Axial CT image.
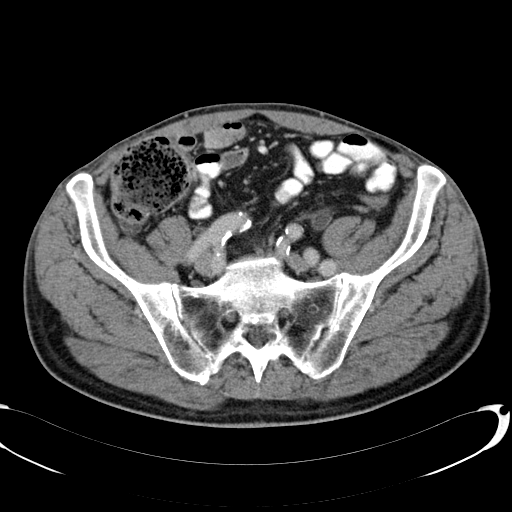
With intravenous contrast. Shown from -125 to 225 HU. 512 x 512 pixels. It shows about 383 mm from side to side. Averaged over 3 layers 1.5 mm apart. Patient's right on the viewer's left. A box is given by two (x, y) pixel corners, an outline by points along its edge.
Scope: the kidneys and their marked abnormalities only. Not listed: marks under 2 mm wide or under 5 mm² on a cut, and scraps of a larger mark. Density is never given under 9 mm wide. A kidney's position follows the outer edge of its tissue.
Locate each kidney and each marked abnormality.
The slice lies below the level of the kidneys, by less than 3 cm; no kidney tissue is cut.